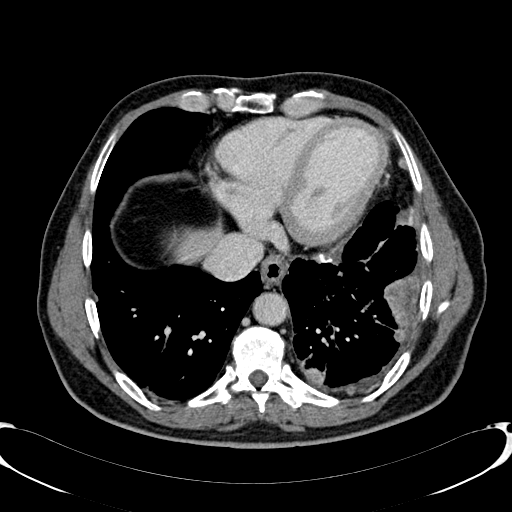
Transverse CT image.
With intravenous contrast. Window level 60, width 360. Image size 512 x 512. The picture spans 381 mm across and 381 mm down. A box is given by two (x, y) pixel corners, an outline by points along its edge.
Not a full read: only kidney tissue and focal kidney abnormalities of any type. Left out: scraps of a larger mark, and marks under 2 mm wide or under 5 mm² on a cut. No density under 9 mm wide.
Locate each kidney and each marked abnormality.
No kidney is on this slice, which lies about 9 cm above the level of the kidneys.